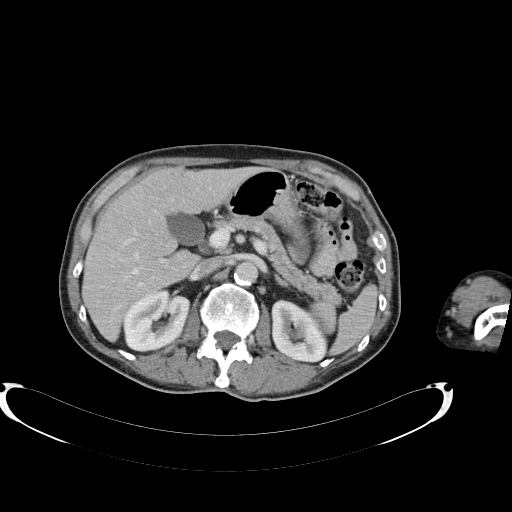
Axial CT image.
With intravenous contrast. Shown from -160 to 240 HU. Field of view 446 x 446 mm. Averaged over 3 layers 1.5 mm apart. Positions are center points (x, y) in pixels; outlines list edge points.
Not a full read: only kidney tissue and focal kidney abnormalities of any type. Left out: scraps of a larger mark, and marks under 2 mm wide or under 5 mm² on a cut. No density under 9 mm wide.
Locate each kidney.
Right kidney tissue: outline (166, 291) (170, 293) (171, 301) (177, 296) (183, 296) (187, 298) (190, 302) (189, 314) (187, 315) (187, 320) (185, 320) (181, 332) (172, 342) (158, 349) (153, 351) (133, 351) (125, 340) (125, 315) (128, 309) (132, 305) (153, 293). Left kidney tissue: outline (282, 300) (289, 301) (309, 311) (320, 326) (326, 340) (326, 351) (321, 361) (304, 362) (287, 356) (283, 354) (278, 349) (275, 342) (273, 342) (272, 308) (275, 304).
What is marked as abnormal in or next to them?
No focal abnormality is marked in either kidney on this image.